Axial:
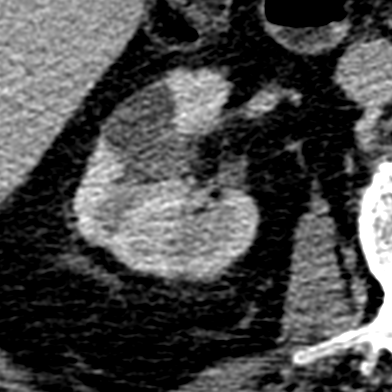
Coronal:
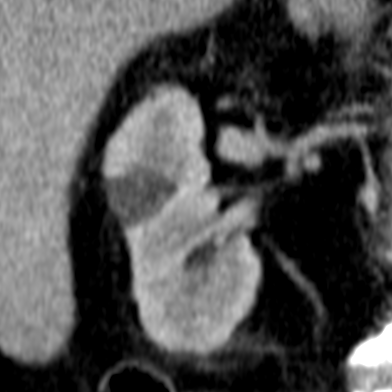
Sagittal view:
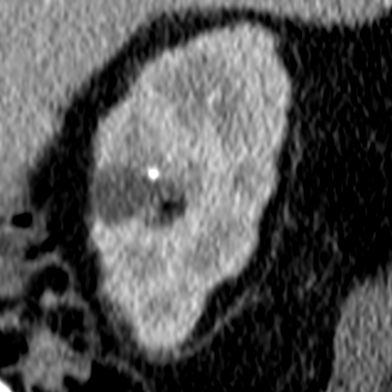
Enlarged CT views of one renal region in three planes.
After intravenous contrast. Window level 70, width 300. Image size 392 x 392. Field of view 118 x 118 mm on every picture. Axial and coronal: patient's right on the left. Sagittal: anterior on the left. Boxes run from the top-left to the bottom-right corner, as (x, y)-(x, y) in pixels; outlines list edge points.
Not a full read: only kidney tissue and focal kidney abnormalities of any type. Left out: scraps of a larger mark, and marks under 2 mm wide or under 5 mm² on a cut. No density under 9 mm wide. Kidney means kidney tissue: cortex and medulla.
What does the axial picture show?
Right kidney tissue: outline (207, 67) (215, 69) (223, 75) (228, 85) (228, 97) (218, 112) (218, 120) (210, 128) (199, 131) (193, 138) (179, 147) (176, 154) (176, 198) (188, 210) (191, 210) (207, 202) (212, 202) (225, 193) (243, 193) (257, 207) (257, 234) (250, 251) (242, 259) (232, 264) (217, 279) (201, 281) (199, 279) (184, 279) (179, 276) (145, 274) (132, 269) (117, 259) (111, 250) (105, 247) (93, 247) (85, 242) (82, 236) (82, 229) (77, 224) (77, 209) (75, 207) (77, 183) (82, 178) (82, 173) (87, 168) (87, 158) (94, 151) (94, 144) (101, 135) (104, 135) (116, 153) (152, 153) (159, 150) (166, 141) (166, 134) (176, 114) (171, 93) (160, 83) (161, 79) (171, 74) (183, 74) (187, 71), cut through its interpolar region.
- Focal abnormality of the right kidney, anterior part, 25 x 18 mm, at (102, 82)-(178, 155); attenuation near 20 HU, darker than the nearby kidney tissue (about 95 HU).
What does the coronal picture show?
Right kidney tissue: outline (168, 86) (183, 87) (197, 100) (203, 130) (202, 145) (208, 160) (210, 179) (219, 200) (218, 209) (245, 229) (248, 240) (260, 256) (260, 281) (247, 316) (229, 339) (207, 356) (198, 356) (190, 351) (167, 351) (150, 341) (141, 320) (130, 283) (129, 242) (124, 224) (127, 222) (138, 222) (145, 217) (155, 216) (173, 194) (172, 185) (153, 172) (128, 172) (111, 182) (106, 180) (102, 164) (121, 120) (148, 92).
- 20 x 15 mm focal abnormality of the right kidney, lateral part, at (106, 170)-(175, 224).
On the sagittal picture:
Right kidney tissue: outline (233, 21) (256, 22) (269, 28) (275, 37) (279, 49) (277, 55) (284, 61) (291, 78) (287, 122) (284, 130) (284, 146) (274, 163) (278, 173) (277, 181) (263, 215) (258, 240) (252, 257) (240, 271) (229, 277) (217, 290) (209, 300) (203, 316) (184, 342) (173, 350) (153, 351) (144, 346) (132, 334) (128, 325) (109, 302) (101, 283) (100, 259) (89, 240) (89, 223) (91, 218) (100, 217) (105, 221) (111, 222) (137, 216) (150, 204) (153, 186) (146, 178) (134, 172) (104, 172) (96, 176) (94, 173) (94, 135) (103, 118) (121, 99) (132, 80) (146, 71) (158, 57) (203, 33).
20 x 17 mm focal abnormality of the right kidney, anterior part, at (87, 170)-(155, 224).
Axial (102, 82)-(178, 155), coronal (106, 170)-(175, 224) and sagittal (87, 170)-(155, 224) show the same focal abnormality: right kidney, anterior part, at the junction of the lower pole and interpolar region, 22 x 21 x 15 mm (transverse x AP x craniocaudal).